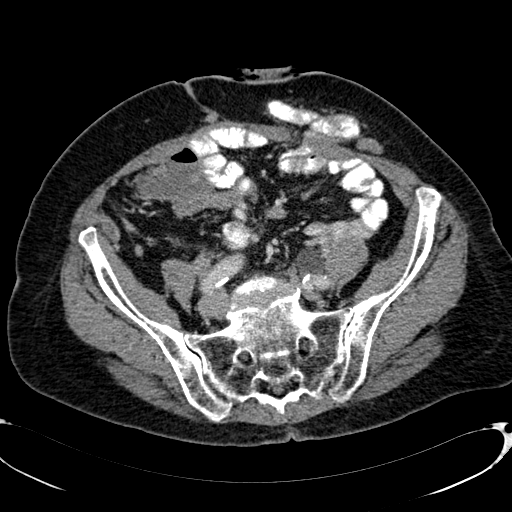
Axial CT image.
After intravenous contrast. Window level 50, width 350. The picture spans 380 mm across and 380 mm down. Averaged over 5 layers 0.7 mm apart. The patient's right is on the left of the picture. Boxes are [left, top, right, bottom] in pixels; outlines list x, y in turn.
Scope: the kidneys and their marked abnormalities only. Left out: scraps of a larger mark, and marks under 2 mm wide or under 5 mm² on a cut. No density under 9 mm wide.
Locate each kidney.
This slice is about 4 cm below the level of the kidneys and shows no kidney.
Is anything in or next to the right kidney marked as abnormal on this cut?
No.
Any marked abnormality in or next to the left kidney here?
No.